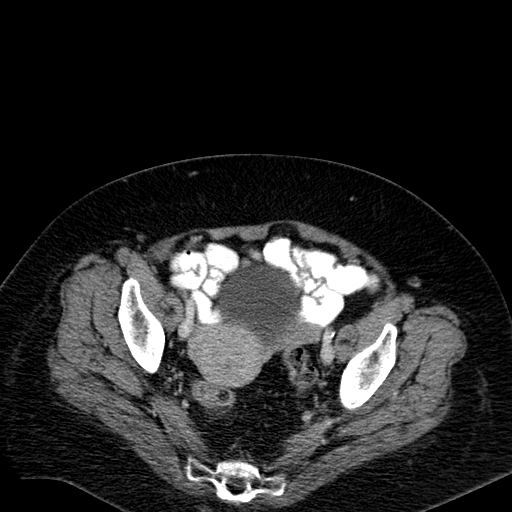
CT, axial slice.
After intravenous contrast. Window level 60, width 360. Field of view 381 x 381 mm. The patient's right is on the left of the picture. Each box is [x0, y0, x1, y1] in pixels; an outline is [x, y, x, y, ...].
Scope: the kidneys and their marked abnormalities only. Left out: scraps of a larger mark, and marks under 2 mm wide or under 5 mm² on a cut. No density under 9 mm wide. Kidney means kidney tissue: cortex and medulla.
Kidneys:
This slice is about 11 cm below the level of the kidneys and shows no kidney.